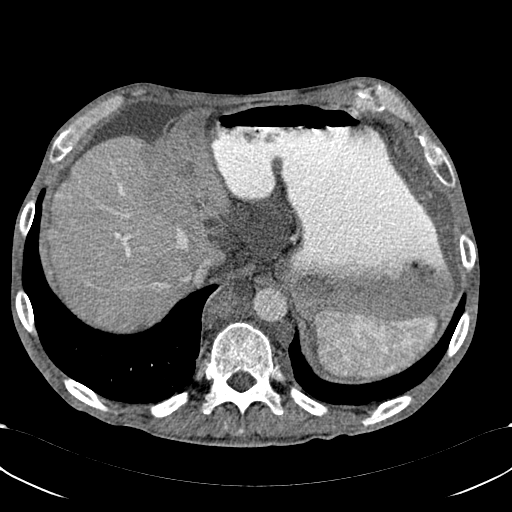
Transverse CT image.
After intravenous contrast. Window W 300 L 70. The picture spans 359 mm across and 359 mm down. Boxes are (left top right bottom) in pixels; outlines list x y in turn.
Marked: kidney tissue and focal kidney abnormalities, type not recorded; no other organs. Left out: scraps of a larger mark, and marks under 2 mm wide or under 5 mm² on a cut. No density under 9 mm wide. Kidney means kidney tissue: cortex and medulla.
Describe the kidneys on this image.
No kidney is on this slice, which lies about 6 cm above the level of the kidney.